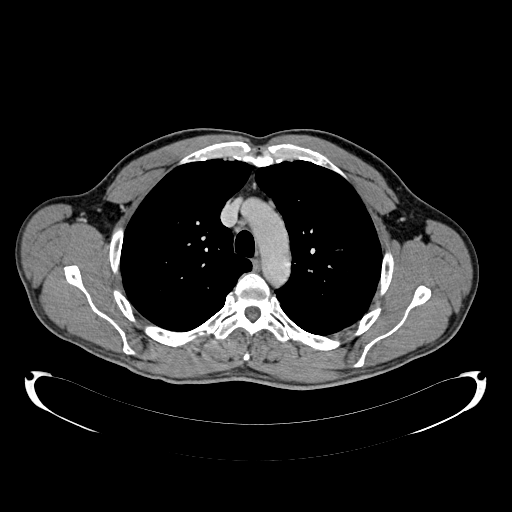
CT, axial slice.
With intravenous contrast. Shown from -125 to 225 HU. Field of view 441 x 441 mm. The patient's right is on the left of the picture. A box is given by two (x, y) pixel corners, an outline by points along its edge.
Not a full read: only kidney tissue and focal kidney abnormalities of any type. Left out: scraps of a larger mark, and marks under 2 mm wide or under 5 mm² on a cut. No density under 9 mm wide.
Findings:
No kidney is on this slice, which lies about 22 cm above the level of the kidneys.